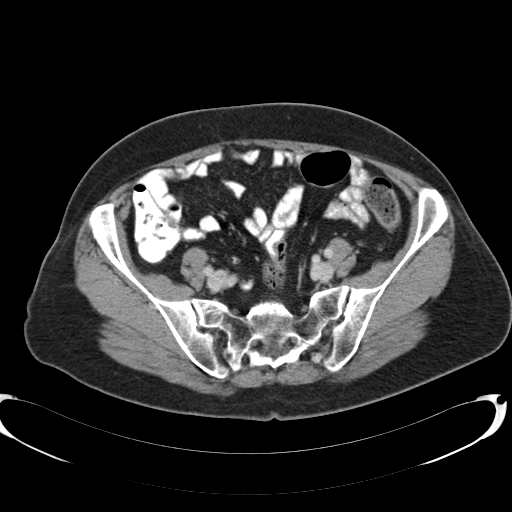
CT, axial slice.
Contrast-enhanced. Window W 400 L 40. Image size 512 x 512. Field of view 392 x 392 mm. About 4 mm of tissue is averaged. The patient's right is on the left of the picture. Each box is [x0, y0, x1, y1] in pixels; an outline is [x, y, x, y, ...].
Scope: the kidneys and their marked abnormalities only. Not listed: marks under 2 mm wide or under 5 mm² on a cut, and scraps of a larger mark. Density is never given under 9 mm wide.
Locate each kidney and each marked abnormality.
No kidney is on this slice, which lies roughly 7 cm below the level of the kidneys.